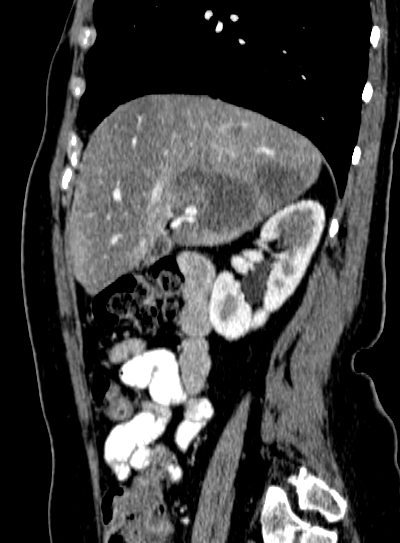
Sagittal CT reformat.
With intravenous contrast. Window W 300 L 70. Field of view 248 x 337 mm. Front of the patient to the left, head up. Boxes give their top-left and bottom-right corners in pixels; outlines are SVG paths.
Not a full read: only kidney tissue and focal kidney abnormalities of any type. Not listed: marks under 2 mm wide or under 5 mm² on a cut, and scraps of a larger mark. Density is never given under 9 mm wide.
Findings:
Right kidney x1=207 y1=198 x2=327 y2=340.
No focal abnormality is marked in the right kidney on this image.